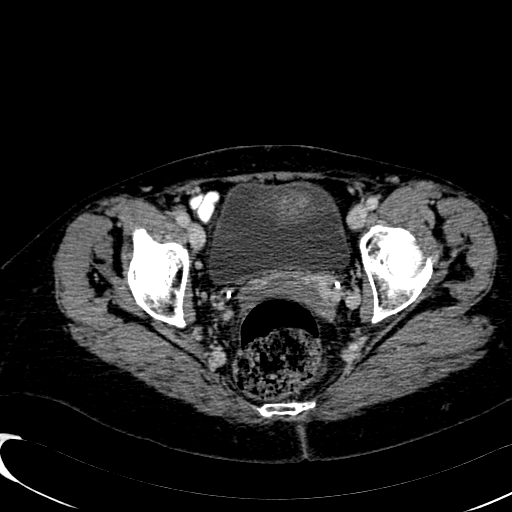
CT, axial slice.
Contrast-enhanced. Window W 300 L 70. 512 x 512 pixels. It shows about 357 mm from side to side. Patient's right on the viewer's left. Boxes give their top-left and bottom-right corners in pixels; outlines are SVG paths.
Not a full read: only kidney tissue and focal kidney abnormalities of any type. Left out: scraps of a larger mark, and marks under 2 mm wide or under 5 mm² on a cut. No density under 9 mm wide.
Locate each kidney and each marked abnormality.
This slice is about 15 cm below the level of the kidneys and shows no kidney.